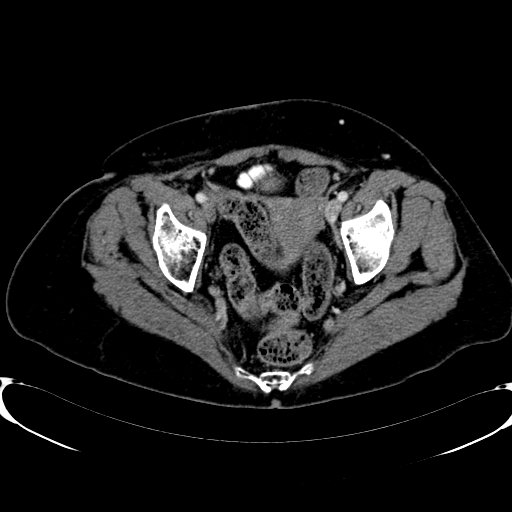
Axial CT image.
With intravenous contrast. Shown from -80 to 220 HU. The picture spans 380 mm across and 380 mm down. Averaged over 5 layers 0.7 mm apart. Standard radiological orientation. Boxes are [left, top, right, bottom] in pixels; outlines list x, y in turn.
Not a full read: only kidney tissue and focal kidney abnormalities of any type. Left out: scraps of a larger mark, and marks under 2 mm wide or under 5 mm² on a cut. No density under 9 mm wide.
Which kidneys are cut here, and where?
This slice is about 13 cm below the level of the kidneys and shows no kidney.
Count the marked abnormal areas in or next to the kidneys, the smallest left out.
None.